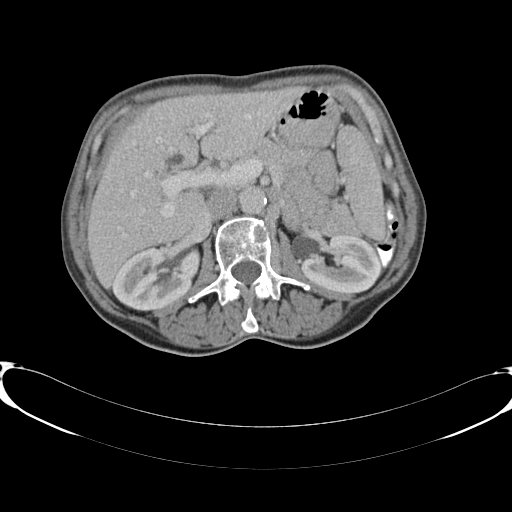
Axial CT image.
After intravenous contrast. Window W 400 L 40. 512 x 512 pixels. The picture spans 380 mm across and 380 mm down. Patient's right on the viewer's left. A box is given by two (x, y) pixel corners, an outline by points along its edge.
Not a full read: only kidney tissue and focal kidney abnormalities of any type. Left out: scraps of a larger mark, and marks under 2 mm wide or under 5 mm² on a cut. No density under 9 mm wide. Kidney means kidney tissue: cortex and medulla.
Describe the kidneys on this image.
Right kidney tissue: outline (146, 249) (157, 249) (163, 252) (165, 254) (165, 262) (163, 266) (167, 270) (169, 268) (169, 271) (173, 274) (176, 274) (181, 269) (184, 260) (190, 256) (195, 255) (197, 261) (192, 286) (186, 295) (177, 302) (152, 311) (136, 310) (125, 306) (117, 298) (114, 288) (115, 280) (122, 267) (136, 255) (148, 250), at the level of its interpolar region. Left kidney tissue: outline (336, 236) (358, 237) (368, 243) (376, 251) (381, 263) (381, 272) (376, 283) (368, 290) (358, 294) (341, 294) (315, 286) (303, 274) (301, 263) (303, 259) (323, 259) (328, 265) (333, 266) (335, 264) (335, 259) (343, 257) (337, 256) (330, 247) (330, 240) (334, 239) (330, 237), at the level of its interpolar region.
Focal lesion of the right kidney, at (137, 290)-(150, 300); seen only at its margin on this cut.
No focal abnormality is marked in the left kidney on this image.